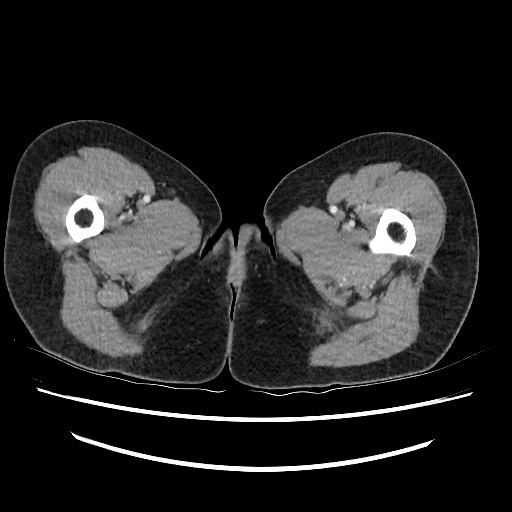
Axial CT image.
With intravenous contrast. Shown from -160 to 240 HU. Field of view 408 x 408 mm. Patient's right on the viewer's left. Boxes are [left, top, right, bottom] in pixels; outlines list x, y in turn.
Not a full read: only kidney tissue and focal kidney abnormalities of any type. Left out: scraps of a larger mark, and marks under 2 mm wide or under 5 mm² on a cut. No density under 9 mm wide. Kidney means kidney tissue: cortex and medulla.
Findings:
No kidney is on this slice, which lies about 27 cm below the level of the kidneys.